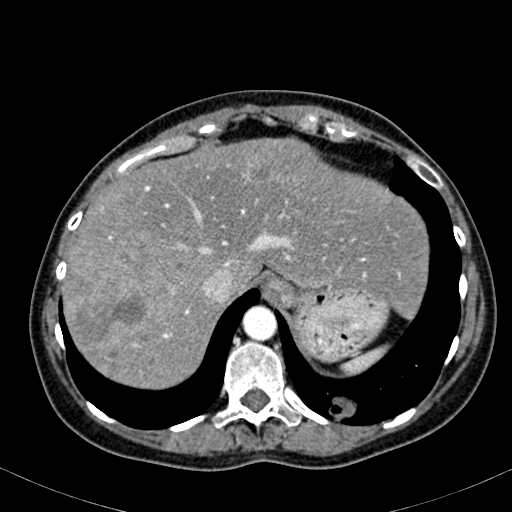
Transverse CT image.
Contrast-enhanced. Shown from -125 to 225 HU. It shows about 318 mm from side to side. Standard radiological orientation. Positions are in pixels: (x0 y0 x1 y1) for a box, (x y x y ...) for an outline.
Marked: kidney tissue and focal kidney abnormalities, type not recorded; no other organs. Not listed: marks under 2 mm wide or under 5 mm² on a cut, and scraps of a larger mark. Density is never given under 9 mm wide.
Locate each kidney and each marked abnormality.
The slice lies above the level of the kidneys, by roughly 3 cm; no kidney tissue is cut.